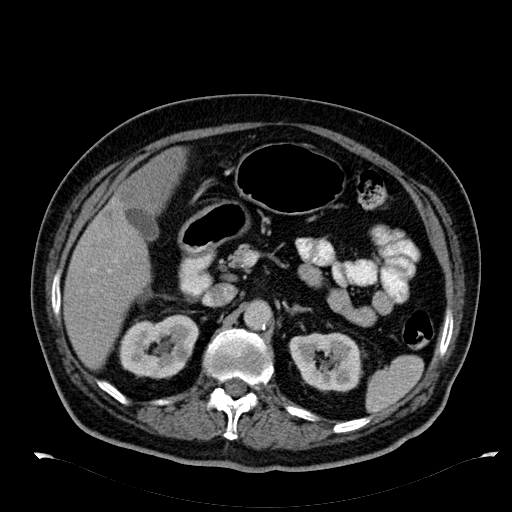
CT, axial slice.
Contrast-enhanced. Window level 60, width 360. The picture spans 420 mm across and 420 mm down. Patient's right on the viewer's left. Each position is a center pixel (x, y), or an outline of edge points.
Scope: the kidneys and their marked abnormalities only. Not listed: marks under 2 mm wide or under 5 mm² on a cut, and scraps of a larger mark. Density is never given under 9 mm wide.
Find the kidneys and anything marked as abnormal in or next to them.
Right kidney tissue: outline (176, 315) (183, 315) (190, 318) (190, 320) (195, 323) (196, 327) (199, 330) (199, 335) (195, 342) (190, 358) (190, 356) (188, 355) (188, 351) (181, 347) (175, 353) (175, 355) (178, 358) (188, 360) (184, 368) (178, 374) (171, 378) (139, 377) (137, 374) (130, 372) (123, 367) (121, 360) (122, 340) (124, 335) (130, 328) (133, 327) (135, 324) (141, 322) (150, 322) (155, 324) (159, 323) (169, 317). Left kidney tissue: outline (315, 333) (323, 335) (340, 333) (349, 336) (352, 340) (355, 341) (358, 349) (360, 350) (361, 358) (361, 378) (360, 382) (355, 388) (347, 391) (321, 390) (307, 384) (302, 378) (300, 370) (297, 368) (293, 360) (293, 357) (291, 356) (290, 341) (295, 336) (305, 336).
| Finding | Site and notes | Size | Density | Location |
|---|---|---|---|---|
| focal abnormality, right kidney | only its edge is cut here | - | - | center (182, 353) |
The left kidney shows no marked focal abnormality here.